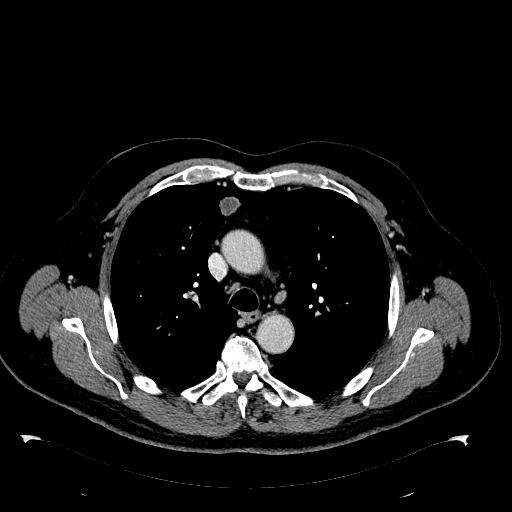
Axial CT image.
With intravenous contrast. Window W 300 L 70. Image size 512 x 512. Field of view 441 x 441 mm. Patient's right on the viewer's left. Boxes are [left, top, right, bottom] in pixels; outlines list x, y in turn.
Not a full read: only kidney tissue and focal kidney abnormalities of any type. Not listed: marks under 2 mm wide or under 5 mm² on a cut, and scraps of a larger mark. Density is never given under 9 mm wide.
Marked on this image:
No kidney is on this slice, which lies about 15 cm above the level of the kidneys.